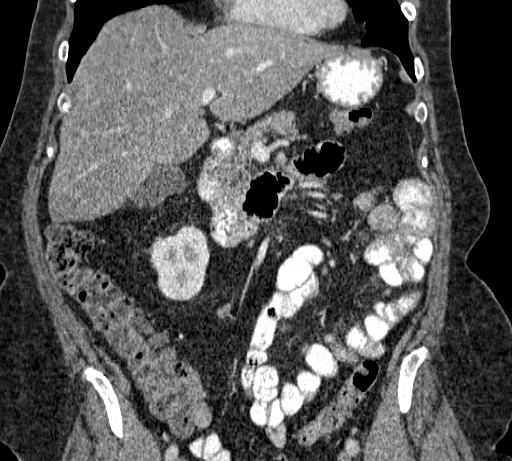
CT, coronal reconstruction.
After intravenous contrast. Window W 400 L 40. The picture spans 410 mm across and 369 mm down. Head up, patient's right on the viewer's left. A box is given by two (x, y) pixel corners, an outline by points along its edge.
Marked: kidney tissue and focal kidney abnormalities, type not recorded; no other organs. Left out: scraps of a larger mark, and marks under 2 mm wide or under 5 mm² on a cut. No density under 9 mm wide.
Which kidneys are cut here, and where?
The right renal parenchyma is at (150, 227)-(210, 302). No left kidney on this image.
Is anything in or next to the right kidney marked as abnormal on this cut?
No. No focal abnormality is recorded in the right kidney on this cut.
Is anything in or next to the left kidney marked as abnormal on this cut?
No.